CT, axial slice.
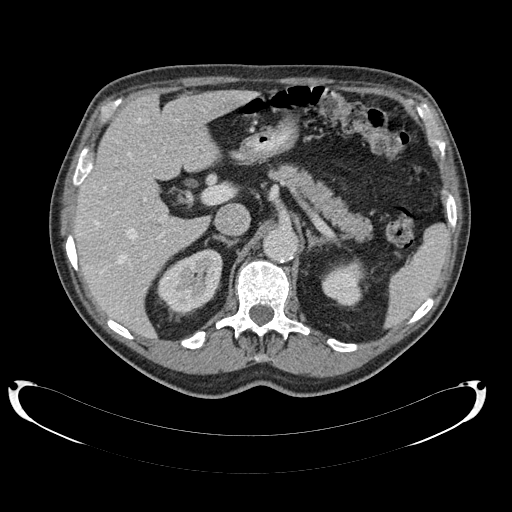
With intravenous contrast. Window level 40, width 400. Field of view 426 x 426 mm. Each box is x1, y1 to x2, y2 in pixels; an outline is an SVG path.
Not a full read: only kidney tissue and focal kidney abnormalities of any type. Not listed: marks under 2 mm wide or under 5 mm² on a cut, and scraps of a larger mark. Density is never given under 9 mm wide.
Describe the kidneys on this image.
The right renal parenchyma is at x1=156 y1=247 x2=224 y2=315, at the level of its upper pole. The left renal parenchyma is at x1=322 y1=264 x2=363 y2=308.
No focal abnormality is marked in either kidney on this image.